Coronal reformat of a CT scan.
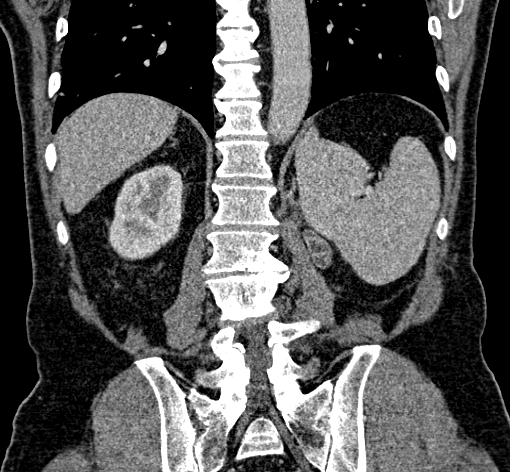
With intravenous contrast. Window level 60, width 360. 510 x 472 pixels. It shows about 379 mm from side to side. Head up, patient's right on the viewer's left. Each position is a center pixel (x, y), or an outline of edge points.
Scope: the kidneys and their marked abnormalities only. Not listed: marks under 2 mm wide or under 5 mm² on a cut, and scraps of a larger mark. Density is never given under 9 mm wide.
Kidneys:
Right kidney tissue: outline (156, 166) (173, 167) (179, 172) (181, 176) (181, 180) (183, 182) (183, 210) (181, 212) (179, 229) (177, 231) (176, 236) (155, 253) (142, 259) (130, 260) (118, 253) (110, 241) (110, 226) (115, 218) (115, 206) (117, 204) (118, 196) (121, 192) (123, 185) (126, 183) (127, 180) (129, 180) (138, 172) (142, 172) (150, 167). The left kidney is not seen on this cut.
The right kidney shows no marked focal lesion here.